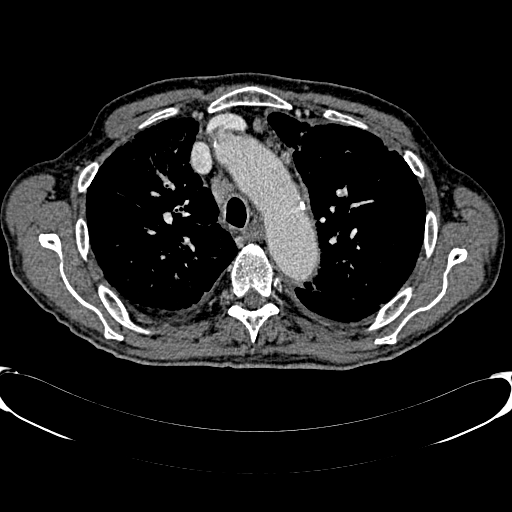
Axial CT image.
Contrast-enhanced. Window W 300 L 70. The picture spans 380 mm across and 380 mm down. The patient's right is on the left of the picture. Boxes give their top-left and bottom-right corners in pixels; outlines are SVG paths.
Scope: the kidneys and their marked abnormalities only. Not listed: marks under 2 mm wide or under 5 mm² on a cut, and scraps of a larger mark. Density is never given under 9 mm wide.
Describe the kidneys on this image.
This slice is about 19 cm above the level of the kidneys and shows no kidney.